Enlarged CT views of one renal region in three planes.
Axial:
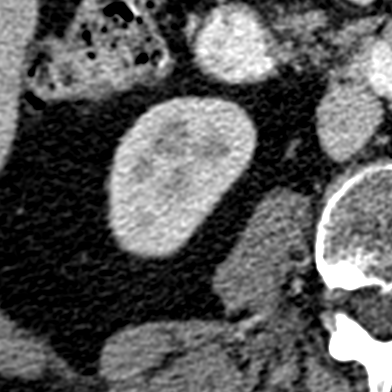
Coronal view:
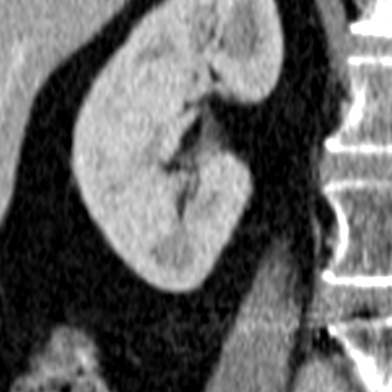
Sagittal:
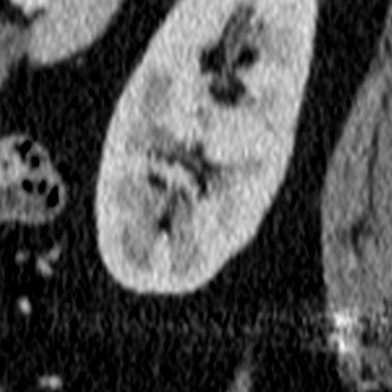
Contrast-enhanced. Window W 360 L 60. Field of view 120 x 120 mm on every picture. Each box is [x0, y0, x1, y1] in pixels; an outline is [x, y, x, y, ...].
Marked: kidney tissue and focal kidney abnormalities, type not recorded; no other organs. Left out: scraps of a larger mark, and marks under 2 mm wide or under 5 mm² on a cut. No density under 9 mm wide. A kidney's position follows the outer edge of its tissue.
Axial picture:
Right kidney tissue: [104, 95, 261, 262]; the slice crosses its lower third.
The right kidney shows no marked focal abnormality here.
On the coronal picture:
Right kidney tissue: [69, 0, 286, 297].
No focal abnormality is recorded in the right kidney on this cut.
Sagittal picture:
Right kidney [92, 0, 320, 298] (partly outside the picture).
The right kidney shows no marked focal abnormality here.